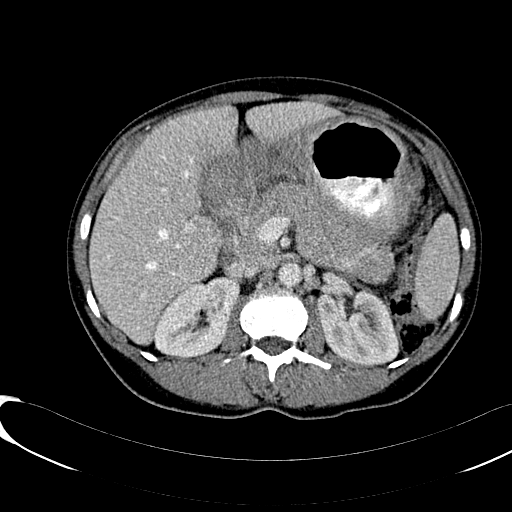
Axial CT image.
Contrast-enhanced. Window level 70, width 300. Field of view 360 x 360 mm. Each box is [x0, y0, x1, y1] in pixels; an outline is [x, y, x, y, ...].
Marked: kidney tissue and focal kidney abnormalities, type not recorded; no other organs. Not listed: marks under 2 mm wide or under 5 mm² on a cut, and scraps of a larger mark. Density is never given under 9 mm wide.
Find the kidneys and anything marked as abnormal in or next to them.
The right renal parenchyma is at [153, 275, 241, 359]. Left kidney [316, 290, 401, 367], at the level of its middle third.
No focal lesion is recorded in either kidney on this cut.